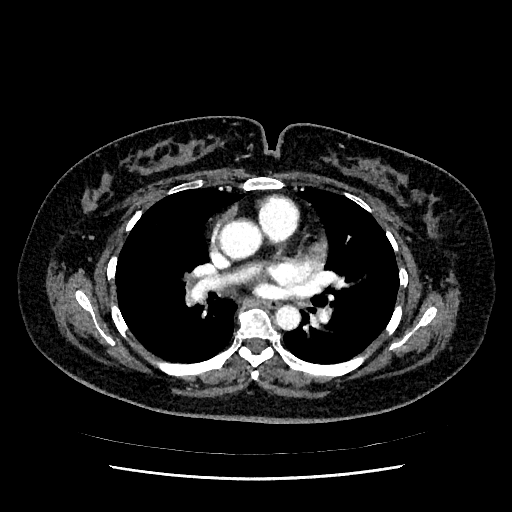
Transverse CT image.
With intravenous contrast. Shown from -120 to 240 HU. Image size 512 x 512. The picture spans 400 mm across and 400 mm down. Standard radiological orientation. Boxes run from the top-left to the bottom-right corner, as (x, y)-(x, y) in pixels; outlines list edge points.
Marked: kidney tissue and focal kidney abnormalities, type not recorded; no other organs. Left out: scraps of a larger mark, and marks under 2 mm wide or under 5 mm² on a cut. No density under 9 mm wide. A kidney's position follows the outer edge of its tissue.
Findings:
No kidney is on this slice, which lies about 12 cm above the level of the kidneys.